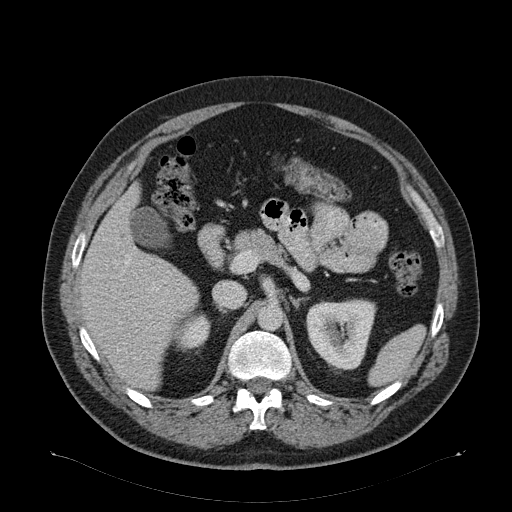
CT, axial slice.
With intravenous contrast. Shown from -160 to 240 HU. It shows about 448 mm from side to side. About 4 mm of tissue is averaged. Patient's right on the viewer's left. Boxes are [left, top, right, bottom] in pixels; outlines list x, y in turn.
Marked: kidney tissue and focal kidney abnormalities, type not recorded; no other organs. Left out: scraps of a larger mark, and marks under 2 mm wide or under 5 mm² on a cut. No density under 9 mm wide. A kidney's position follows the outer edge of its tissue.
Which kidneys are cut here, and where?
The right renal parenchyma is at [175, 315, 211, 349], at the level of its upper third. Left kidney [305, 299, 376, 371].
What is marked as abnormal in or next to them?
No focal abnormality is marked in either kidney on this image.